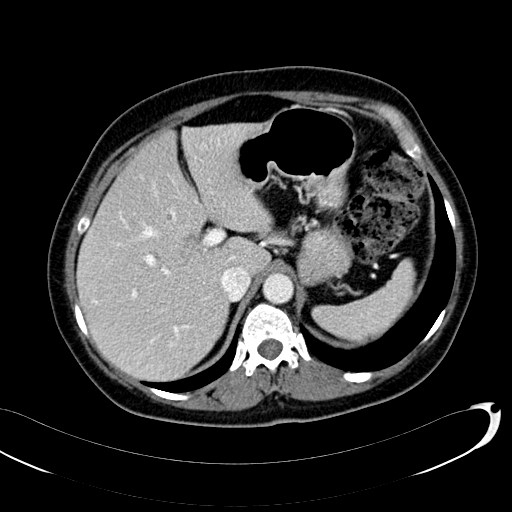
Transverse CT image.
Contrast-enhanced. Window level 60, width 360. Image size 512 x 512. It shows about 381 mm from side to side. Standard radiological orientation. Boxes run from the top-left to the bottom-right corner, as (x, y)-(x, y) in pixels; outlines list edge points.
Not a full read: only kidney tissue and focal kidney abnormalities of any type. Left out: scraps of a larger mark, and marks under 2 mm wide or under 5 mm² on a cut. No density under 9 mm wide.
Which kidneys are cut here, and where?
No kidney is on this slice, which lies less than 3 cm above the level of the kidneys.
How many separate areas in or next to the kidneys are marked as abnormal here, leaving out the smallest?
None.